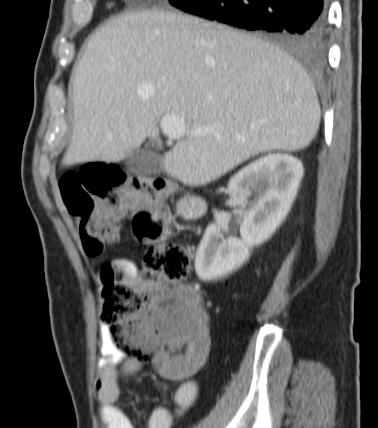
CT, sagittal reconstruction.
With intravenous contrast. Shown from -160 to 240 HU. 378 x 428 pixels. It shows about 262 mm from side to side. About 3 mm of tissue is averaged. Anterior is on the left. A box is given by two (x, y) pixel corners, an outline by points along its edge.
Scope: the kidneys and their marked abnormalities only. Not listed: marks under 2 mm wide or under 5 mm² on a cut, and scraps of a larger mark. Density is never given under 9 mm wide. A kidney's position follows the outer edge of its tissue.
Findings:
Right kidney tissue: outline (271, 154) (286, 154) (296, 158) (302, 163) (302, 177) (293, 194) (290, 210) (276, 229) (265, 240) (249, 251) (247, 257) (239, 268) (222, 275) (216, 279) (204, 280) (196, 271) (196, 260) (197, 251) (208, 228) (211, 225) (214, 225) (224, 238) (228, 240) (237, 240) (241, 235) (241, 228) (244, 225) (243, 218) (245, 211) (259, 198) (258, 192) (255, 189) (250, 189) (244, 193) (230, 194) (228, 185) (230, 180) (235, 177) (240, 170) (244, 169) (260, 158).
No focal abnormality is recorded in the right kidney on this cut.